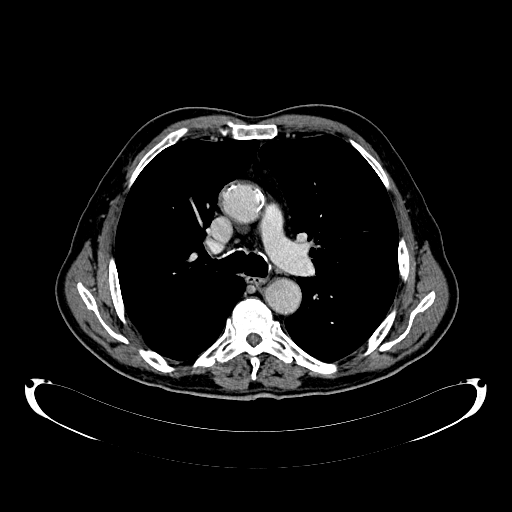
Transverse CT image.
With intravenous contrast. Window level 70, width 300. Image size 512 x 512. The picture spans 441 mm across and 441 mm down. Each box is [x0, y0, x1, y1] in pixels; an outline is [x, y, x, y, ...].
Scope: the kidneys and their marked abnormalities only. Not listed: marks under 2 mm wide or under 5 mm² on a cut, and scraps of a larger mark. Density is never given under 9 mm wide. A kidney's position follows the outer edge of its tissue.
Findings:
The slice lies above the level of the kidneys, by roughly 16 cm; no kidney tissue is cut.